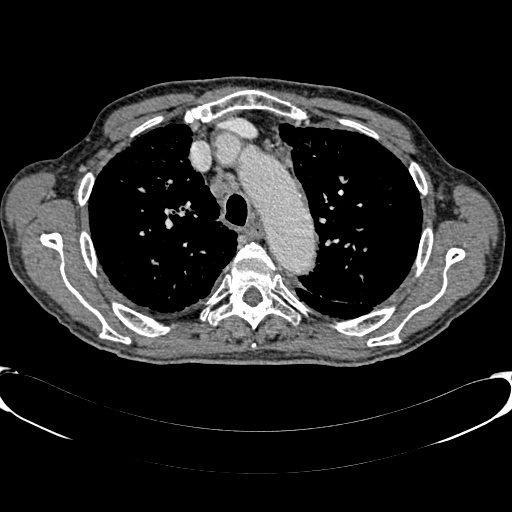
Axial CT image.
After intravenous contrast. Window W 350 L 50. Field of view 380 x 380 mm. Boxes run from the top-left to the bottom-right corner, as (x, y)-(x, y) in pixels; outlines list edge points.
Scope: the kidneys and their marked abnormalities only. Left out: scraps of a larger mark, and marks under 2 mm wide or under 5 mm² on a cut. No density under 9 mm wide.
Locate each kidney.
No kidney is on this slice, which lies roughly 20 cm above the level of the kidneys.
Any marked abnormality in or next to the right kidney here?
No.
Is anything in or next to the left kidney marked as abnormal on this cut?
No.